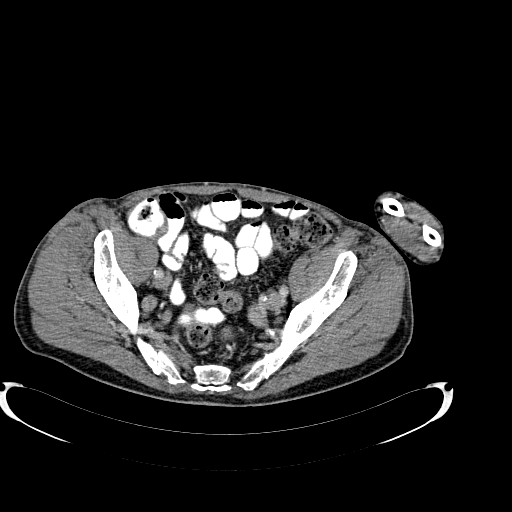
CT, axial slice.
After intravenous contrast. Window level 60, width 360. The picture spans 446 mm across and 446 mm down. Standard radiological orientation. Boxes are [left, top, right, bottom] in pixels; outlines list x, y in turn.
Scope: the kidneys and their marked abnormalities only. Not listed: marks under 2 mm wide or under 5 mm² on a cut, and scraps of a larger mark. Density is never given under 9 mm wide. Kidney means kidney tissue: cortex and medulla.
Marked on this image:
This slice is roughly 10 cm below the level of the kidneys and shows no kidney.